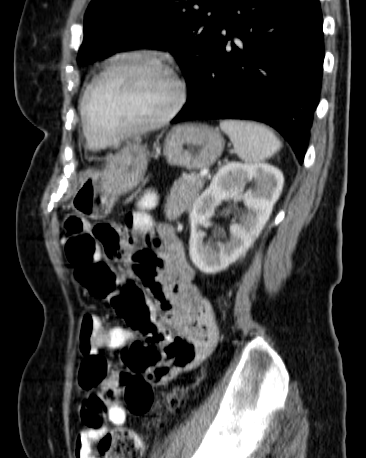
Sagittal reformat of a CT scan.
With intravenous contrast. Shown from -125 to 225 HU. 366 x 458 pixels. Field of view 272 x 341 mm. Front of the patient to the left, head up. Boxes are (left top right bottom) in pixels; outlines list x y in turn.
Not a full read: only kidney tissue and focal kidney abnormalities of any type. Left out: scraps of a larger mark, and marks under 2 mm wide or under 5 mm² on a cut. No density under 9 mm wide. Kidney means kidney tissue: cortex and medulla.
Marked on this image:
Left kidney tissue: (187 160 286 276).
5 x 3 mm focal lesion of the left kidney, upper third, at (255 167 264 174).